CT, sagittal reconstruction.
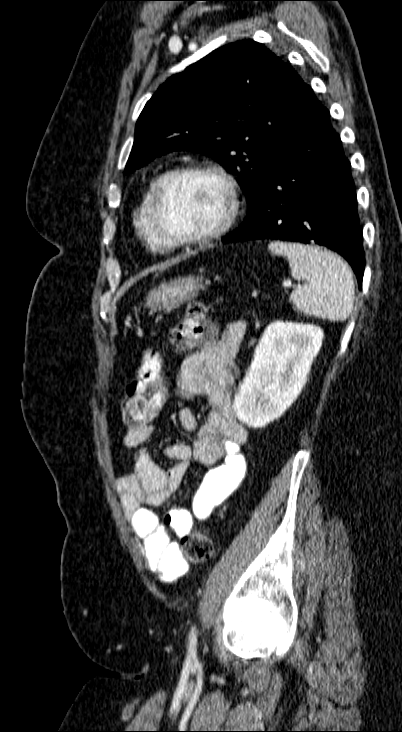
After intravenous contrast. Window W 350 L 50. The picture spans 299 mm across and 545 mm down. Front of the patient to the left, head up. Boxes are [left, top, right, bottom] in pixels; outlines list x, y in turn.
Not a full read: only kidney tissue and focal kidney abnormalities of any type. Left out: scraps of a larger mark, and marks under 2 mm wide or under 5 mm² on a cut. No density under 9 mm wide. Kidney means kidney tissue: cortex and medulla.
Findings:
Left kidney [231, 320, 326, 432].
The left kidney shows no marked lesion here.